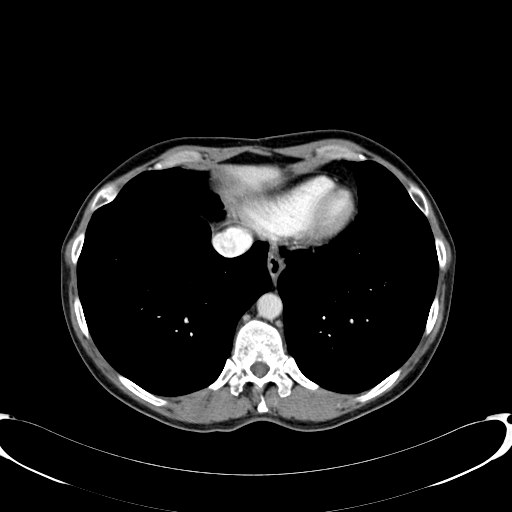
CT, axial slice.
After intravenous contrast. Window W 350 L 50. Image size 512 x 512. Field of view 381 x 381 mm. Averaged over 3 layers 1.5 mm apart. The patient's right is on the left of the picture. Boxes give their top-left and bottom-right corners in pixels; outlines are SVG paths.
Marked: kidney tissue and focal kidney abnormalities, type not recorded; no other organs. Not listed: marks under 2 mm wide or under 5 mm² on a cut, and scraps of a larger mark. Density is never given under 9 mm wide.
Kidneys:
The slice lies above the level of the kidneys, by about 5 cm; no kidney tissue is cut.